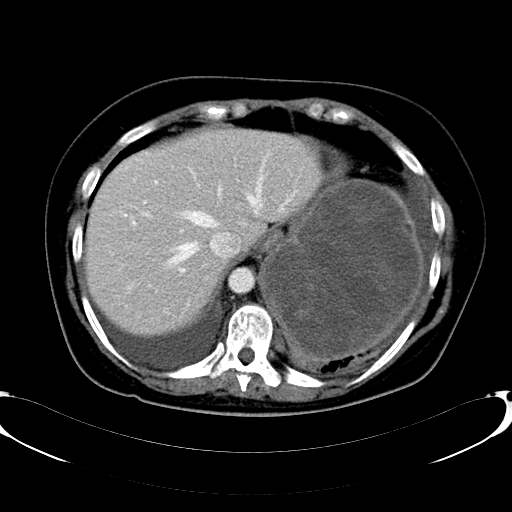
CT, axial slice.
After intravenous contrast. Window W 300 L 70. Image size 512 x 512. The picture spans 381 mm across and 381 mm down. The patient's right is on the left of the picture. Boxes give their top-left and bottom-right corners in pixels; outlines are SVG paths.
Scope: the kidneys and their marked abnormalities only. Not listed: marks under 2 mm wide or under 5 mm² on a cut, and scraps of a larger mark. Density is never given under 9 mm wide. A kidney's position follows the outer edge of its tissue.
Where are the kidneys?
This slice is less than 3 cm above the level of the kidneys and shows no kidney.
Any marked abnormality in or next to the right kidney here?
No.
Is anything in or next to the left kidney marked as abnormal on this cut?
No.